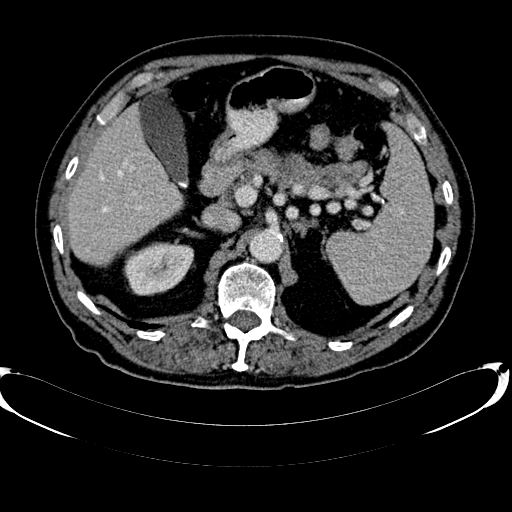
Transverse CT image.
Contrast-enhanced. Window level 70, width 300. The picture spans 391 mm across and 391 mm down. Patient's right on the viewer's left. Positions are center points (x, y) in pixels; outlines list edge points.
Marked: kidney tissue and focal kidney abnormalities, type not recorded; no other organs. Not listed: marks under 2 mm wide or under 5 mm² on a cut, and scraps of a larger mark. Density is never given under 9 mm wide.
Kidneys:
Right kidney tissue: outline (153, 244) (189, 246) (192, 252) (194, 253) (194, 258) (192, 259) (191, 266) (187, 271) (186, 275) (183, 277) (181, 282) (176, 284) (174, 287) (167, 289) (166, 291) (155, 292) (148, 296) (137, 295) (131, 288) (130, 283) (128, 282) (126, 274) (127, 262) (132, 255) (138, 253) (145, 247), at the level of its upper pole. No left kidney on this image.
No focal abnormality is marked in the right kidney on this image.